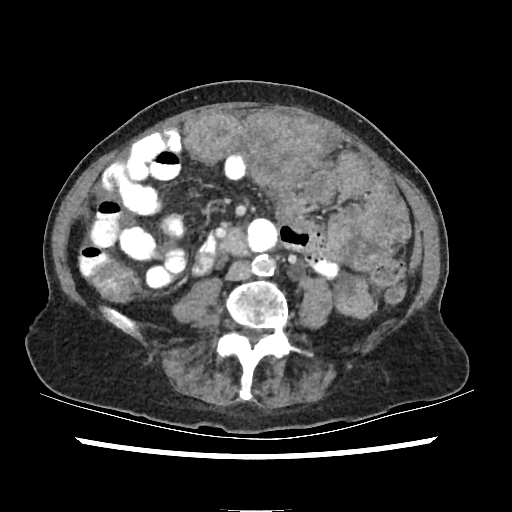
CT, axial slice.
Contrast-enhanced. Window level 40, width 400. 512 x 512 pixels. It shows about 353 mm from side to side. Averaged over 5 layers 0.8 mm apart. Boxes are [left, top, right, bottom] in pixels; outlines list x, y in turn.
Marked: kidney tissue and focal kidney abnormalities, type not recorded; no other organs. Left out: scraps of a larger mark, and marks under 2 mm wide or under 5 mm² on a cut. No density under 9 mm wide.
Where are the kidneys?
The slice lies below the level of the kidneys, by less than 3 cm; no kidney tissue is cut.
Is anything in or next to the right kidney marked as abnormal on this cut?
No.
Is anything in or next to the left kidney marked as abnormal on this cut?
No.